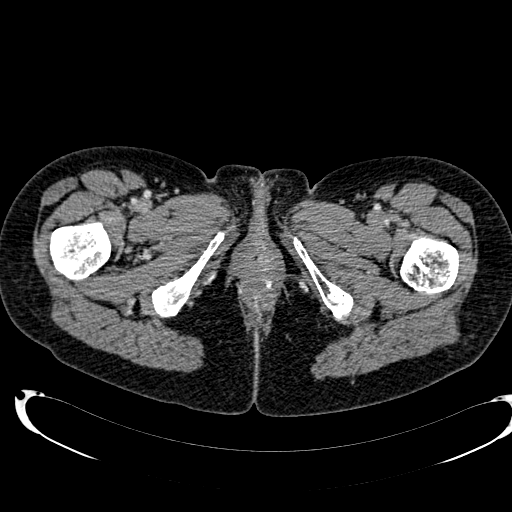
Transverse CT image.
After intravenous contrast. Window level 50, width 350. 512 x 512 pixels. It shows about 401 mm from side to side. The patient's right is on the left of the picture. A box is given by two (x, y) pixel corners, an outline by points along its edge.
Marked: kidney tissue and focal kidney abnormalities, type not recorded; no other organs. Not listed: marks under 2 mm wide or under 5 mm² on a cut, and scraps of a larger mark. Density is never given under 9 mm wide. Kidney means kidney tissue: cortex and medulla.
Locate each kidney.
The slice lies below the level of the kidneys, by roughly 19 cm; no kidney tissue is cut.
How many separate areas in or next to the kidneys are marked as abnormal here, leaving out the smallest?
None.